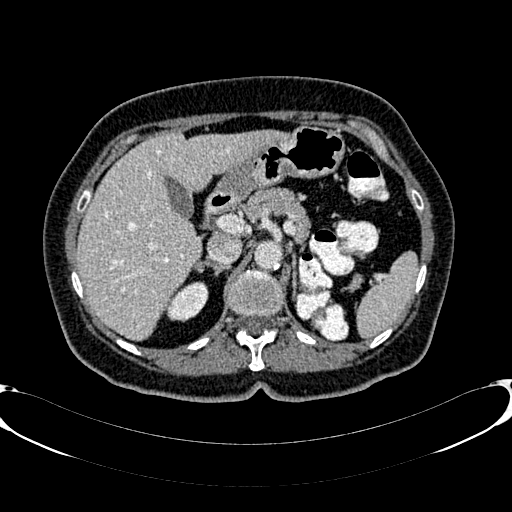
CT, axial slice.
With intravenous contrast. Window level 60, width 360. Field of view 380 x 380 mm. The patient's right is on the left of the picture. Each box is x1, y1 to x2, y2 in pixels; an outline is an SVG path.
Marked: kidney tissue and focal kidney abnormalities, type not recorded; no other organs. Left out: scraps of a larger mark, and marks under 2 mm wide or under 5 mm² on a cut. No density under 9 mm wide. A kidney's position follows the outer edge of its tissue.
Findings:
Right kidney tissue: outline M194 281H203L206 284L208 288V300L206 304L198 315L185 322L169 320L167 310L172 301L183 288Z, cut through its upper third. No left kidney on this image.
The right kidney shows no marked focal abnormality here.